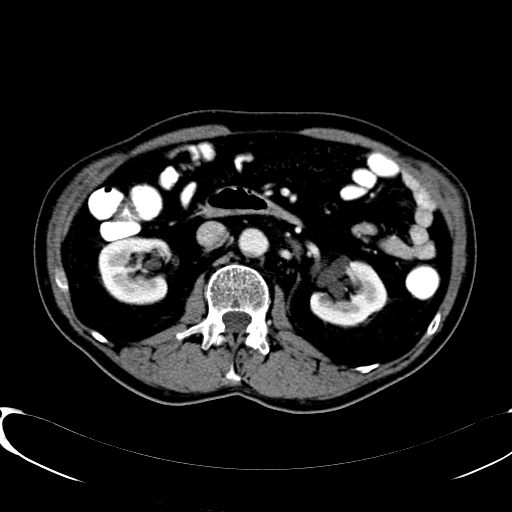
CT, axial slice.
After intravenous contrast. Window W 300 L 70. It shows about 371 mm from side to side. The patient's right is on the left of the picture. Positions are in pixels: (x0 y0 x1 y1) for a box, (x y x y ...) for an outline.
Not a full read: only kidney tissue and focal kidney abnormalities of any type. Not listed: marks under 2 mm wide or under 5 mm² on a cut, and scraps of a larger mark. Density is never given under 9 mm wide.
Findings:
Right kidney tissue: outline (129 238 157 239 166 243 168 249 170 250 170 258 164 257 159 252 153 250 147 253 145 251 138 251 134 253 130 259 129 266 132 268 134 275 136 277 141 276 149 280 154 279 155 277 161 277 166 282 166 295 163 299 154 302 153 304 137 305 128 304 127 302 120 301 119 299 113 297 109 293 108 289 105 287 104 281 102 280 101 270 99 269 99 257 101 256 102 251 112 242). Left kidney tissue: outline (352 261 364 262 365 264 371 266 377 273 382 283 384 284 387 293 386 304 384 308 380 311 372 313 364 322 357 324 356 326 341 326 340 324 326 322 325 320 320 319 315 313 313 313 312 309 310 308 312 295 315 293 322 293 326 295 331 301 334 302 350 301 351 298 354 297 360 290 359 283 349 269 348 264); the slice crosses its middle third.
No focal lesion is recorded in either kidney on this cut.